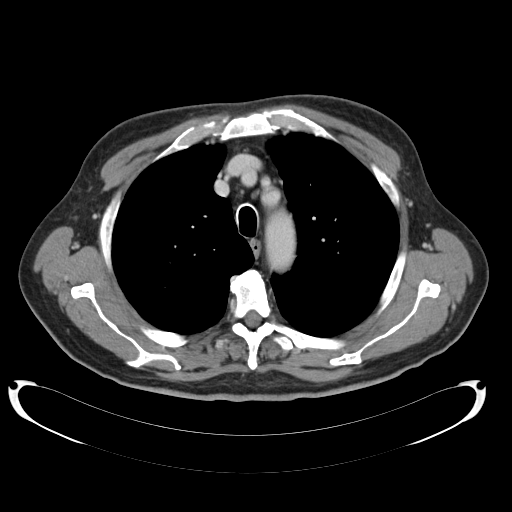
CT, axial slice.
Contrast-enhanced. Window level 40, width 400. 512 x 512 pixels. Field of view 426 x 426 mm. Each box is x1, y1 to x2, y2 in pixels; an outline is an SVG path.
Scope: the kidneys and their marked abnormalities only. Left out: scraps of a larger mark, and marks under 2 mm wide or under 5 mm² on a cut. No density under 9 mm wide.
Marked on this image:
The slice lies above the level of the kidneys, by roughly 21 cm; no kidney tissue is cut.